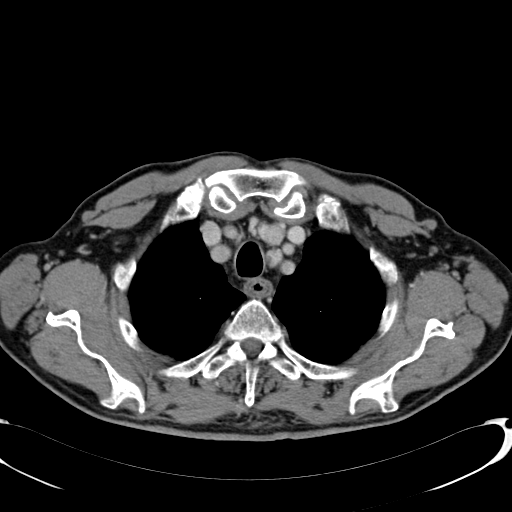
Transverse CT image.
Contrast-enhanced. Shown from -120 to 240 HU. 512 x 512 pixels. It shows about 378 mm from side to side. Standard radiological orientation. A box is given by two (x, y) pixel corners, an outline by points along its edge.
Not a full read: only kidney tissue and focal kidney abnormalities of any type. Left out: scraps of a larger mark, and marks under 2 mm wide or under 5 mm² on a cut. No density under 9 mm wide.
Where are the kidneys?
The slice lies above the level of the kidneys, by about 27 cm; no kidney tissue is cut.
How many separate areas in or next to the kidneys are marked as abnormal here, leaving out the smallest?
None.